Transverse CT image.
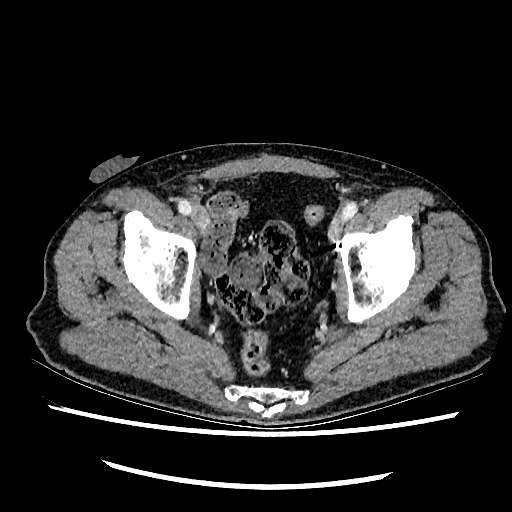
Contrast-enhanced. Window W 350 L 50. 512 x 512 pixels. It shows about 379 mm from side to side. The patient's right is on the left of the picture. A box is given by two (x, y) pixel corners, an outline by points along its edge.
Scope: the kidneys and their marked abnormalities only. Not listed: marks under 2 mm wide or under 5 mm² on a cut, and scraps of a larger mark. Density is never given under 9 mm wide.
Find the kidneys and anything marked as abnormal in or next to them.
This slice is about 15 cm below the level of the kidneys and shows no kidney.